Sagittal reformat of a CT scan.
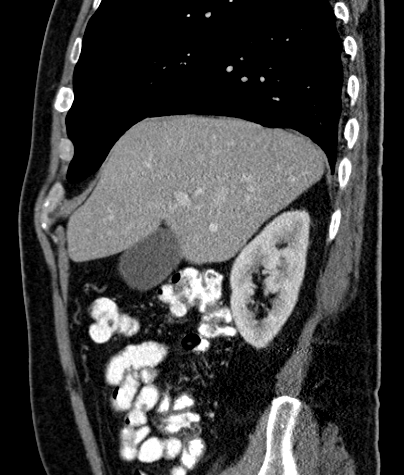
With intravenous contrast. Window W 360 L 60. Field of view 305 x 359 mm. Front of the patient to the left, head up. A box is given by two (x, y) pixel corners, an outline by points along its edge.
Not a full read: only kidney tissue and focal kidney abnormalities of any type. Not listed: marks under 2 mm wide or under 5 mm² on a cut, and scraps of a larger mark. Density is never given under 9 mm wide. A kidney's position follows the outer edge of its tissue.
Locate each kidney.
Right kidney tissue: (228, 208)-(312, 350).
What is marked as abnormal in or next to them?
The right kidney shows no marked abnormality here.